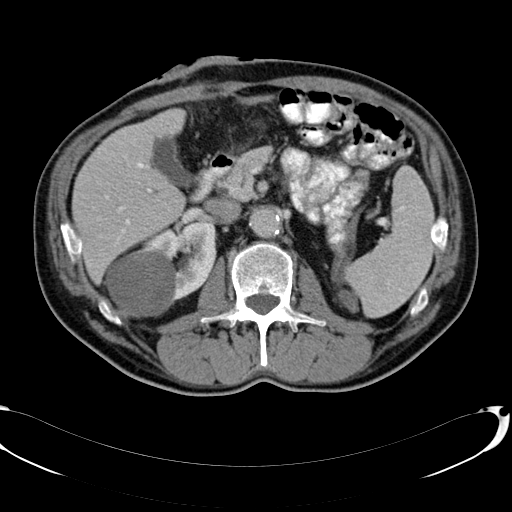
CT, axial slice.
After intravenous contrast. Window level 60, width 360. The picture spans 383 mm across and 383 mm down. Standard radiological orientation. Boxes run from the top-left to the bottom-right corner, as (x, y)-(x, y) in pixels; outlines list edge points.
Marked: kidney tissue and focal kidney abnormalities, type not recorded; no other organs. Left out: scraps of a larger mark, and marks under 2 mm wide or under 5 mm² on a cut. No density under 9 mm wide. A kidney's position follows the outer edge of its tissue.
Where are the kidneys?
Right kidney tissue: outline (198, 221) (214, 223) (215, 250) (217, 251) (217, 255) (215, 256) (213, 267) (211, 268) (210, 273) (207, 276) (206, 281) (203, 283) (203, 285) (200, 286) (197, 290) (192, 291) (191, 293) (184, 295) (183, 297) (173, 299) (176, 286) (175, 275) (177, 271) (182, 269) (186, 265) (187, 259) (190, 256) (190, 255) (184, 253) (183, 251) (179, 251) (175, 257) (168, 259) (159, 251) (152, 251) (147, 253) (143, 251) (144, 247) (147, 245) (148, 241) (151, 241) (164, 231) (172, 230) (176, 234) (177, 234) (178, 231) (176, 229) (181, 231) (184, 227). No left kidney on this image.
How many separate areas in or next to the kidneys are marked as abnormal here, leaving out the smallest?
One.
The right kidney has an abnormality of 5.5 x 5.1 cm, posterolateral part, outline (138, 250) (143, 250) (146, 253) (151, 251) (162, 252) (169, 259) (172, 260) (171, 262) (177, 273) (175, 276) (176, 287) (174, 291) (174, 297) (166, 310) (158, 315) (137, 315) (129, 313) (124, 309) (120, 308) (112, 299) (110, 292) (107, 286) (105, 285) (105, 270) (106, 267) (110, 264) (110, 262) (112, 260) (118, 261) (126, 255); mean about 35 HU, hypodense to the adjacent parenchyma (110 HU).